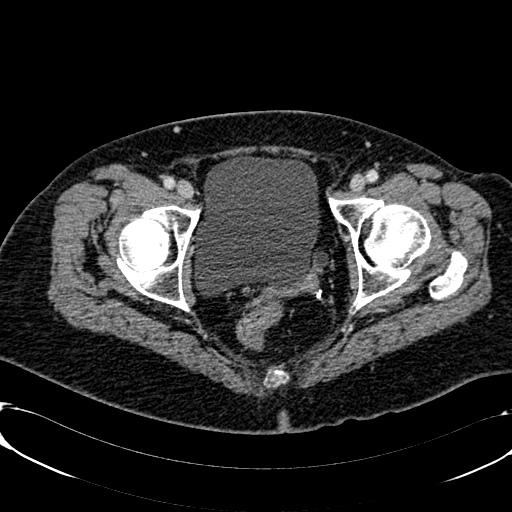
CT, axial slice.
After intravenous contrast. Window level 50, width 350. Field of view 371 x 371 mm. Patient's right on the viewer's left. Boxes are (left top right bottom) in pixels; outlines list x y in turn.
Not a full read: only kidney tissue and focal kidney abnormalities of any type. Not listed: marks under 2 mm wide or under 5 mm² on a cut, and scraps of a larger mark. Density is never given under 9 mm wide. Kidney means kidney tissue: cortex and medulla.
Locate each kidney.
The slice lies below the level of the kidneys, by about 16 cm; no kidney tissue is cut.
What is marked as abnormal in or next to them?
None.